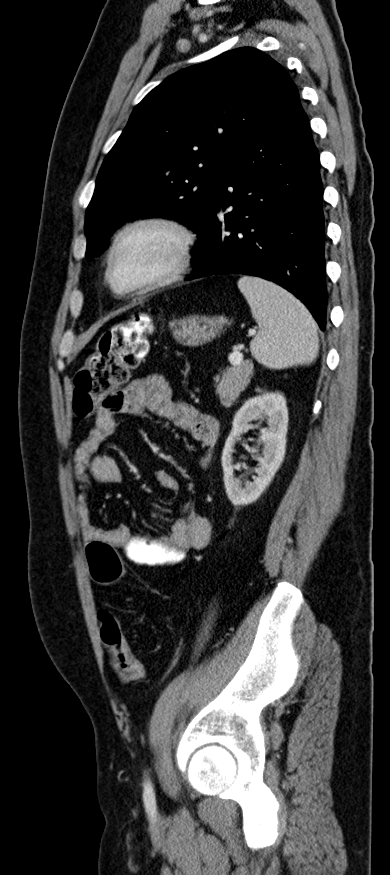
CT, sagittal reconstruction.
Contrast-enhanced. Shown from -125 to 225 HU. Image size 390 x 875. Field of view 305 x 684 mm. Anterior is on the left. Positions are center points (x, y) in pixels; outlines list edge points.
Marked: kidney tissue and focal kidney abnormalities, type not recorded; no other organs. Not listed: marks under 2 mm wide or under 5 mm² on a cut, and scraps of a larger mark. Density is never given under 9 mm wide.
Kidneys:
Left kidney tissue: outline (267, 392) (277, 392) (282, 394) (286, 400) (288, 408) (287, 441) (283, 461) (268, 487) (257, 500) (249, 505) (233, 505) (228, 498) (223, 480) (222, 451) (225, 445) (225, 441) (231, 434) (233, 420) (238, 410) (252, 397).
No abnormality is recorded in the left kidney on this cut.